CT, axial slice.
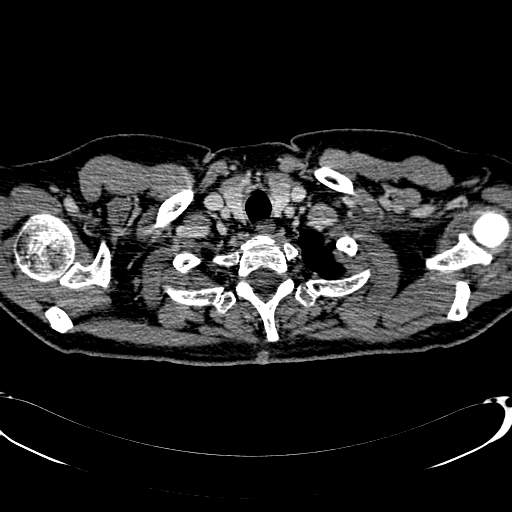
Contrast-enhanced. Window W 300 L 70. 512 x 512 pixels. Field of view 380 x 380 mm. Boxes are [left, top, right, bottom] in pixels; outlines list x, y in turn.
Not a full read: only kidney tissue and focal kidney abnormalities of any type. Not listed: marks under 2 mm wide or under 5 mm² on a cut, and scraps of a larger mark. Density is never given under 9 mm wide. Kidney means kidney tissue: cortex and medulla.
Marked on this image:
This slice is about 24 cm above the level of the kidneys and shows no kidney.